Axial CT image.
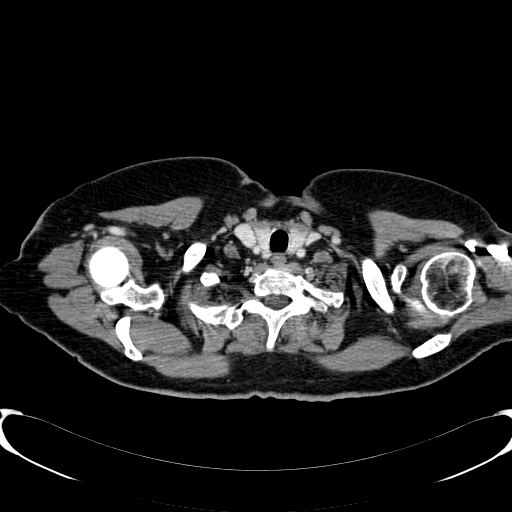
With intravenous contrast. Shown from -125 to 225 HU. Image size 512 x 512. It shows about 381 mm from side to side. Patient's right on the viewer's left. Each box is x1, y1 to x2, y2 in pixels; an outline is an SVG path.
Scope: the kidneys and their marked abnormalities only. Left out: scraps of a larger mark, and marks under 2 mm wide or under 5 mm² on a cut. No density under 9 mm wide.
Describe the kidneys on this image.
No kidney is on this slice, which lies about 29 cm above the level of the kidneys.